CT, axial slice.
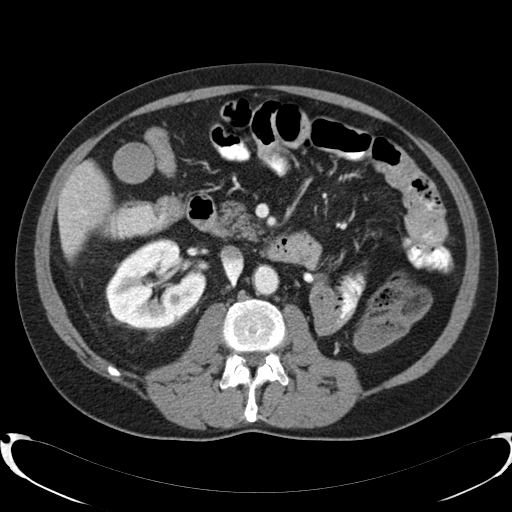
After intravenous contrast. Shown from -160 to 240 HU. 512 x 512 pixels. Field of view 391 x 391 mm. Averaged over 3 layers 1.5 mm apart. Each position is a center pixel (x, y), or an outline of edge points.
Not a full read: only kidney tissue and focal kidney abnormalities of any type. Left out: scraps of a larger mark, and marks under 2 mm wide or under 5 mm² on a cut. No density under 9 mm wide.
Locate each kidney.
Right kidney tissue: outline (160, 241) (173, 242) (178, 246) (178, 263) (172, 270) (169, 271) (168, 274) (164, 276) (158, 275) (156, 271) (152, 271) (148, 273) (145, 277) (147, 283) (145, 283) (144, 284) (152, 284) (152, 293) (151, 297) (149, 298) (149, 300) (157, 300) (160, 302) (162, 297) (170, 288) (180, 283) (187, 275) (191, 273) (200, 272) (204, 275) (204, 277) (206, 278) (206, 288) (204, 289) (202, 296) (199, 298) (196, 304) (172, 325) (161, 327) (160, 329) (139, 329) (138, 327) (130, 326) (127, 323) (118, 321) (113, 316) (113, 314) (111, 313) (109, 301) (107, 300) (107, 287) (109, 286) (111, 280) (117, 273) (120, 265) (127, 258) (129, 258) (136, 251) (142, 249) (144, 246) (154, 244) (155, 242); the slice crosses its middle third. The left kidney is absent.
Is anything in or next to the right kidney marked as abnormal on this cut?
Yes. Abnormality of the right kidney, at center (196, 271); smaller than 5 mm in this plane.
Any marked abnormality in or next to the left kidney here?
No.